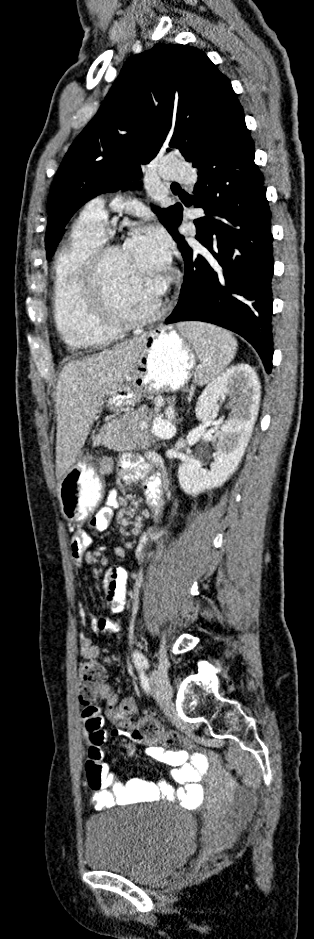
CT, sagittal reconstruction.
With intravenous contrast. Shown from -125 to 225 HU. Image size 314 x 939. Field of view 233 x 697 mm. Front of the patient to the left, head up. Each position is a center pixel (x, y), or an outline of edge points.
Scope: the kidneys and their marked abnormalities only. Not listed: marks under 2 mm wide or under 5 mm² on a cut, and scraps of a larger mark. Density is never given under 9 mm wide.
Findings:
Left kidney tissue: outline (242, 362) (249, 364) (256, 370) (261, 386) (260, 406) (257, 413) (256, 423) (254, 425) (248, 446) (243, 454) (243, 457) (237, 470) (223, 485) (198, 494) (188, 494) (180, 486) (179, 466) (184, 461) (198, 461) (206, 469) (209, 469) (211, 467) (211, 463) (214, 460) (214, 452) (216, 450) (215, 445) (217, 443) (217, 440) (214, 437) (214, 434) (219, 429) (226, 418) (229, 416) (231, 411) (231, 399) (227, 396) (222, 400) (221, 408) (219, 410) (217, 417) (212, 422) (204, 422) (196, 416) (196, 405) (198, 403) (198, 400) (202, 392) (217, 378) (220, 377) (227, 368) (240, 364).
No focal abnormality is recorded in the left kidney on this cut.